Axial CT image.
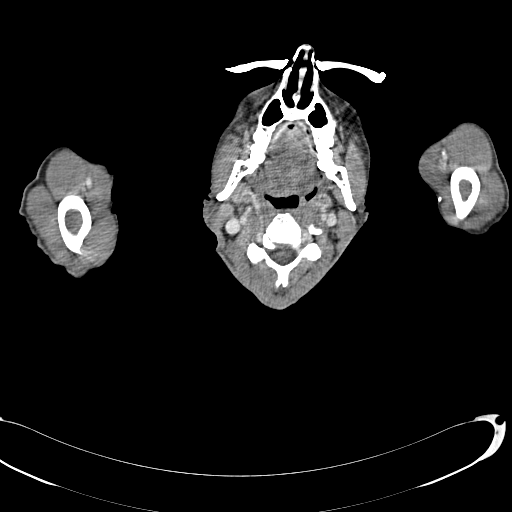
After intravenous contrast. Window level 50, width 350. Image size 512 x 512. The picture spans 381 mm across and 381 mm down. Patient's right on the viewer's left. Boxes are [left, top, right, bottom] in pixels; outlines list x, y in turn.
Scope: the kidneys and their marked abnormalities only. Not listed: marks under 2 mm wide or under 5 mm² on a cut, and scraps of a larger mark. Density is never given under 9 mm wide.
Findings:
This slice is roughly 40 cm above the level of the kidney and shows no kidney.